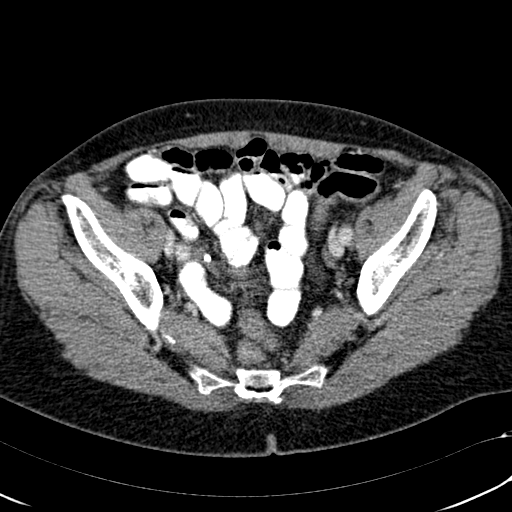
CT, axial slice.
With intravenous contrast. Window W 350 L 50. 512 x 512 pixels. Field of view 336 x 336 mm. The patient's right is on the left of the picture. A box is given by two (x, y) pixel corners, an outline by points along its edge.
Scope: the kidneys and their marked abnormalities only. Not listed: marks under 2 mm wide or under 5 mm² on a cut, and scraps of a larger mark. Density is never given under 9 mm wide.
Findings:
This slice is about 11 cm below the level of the kidneys and shows no kidney.